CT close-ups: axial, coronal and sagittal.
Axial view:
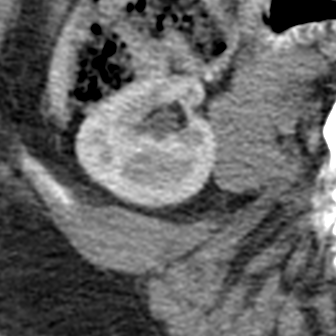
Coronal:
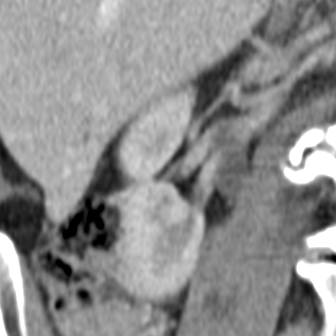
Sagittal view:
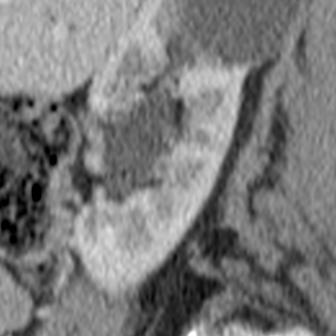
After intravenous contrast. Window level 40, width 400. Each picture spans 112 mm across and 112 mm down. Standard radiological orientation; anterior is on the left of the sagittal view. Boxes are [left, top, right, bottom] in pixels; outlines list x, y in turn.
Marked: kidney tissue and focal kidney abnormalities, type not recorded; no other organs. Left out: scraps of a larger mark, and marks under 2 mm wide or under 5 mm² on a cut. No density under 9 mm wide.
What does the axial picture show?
Right kidney tissue: outline [156, 71, 167, 71, 171, 76, 181, 76, 186, 79, 191, 79, 202, 87, 203, 103, 200, 107, 200, 113, 208, 121, 210, 132, 213, 137, 213, 169, 205, 179, 200, 192, 189, 198, 175, 200, 171, 205, 136, 205, 132, 200, 123, 200, 119, 198, 111, 190, 103, 187, 100, 182, 97, 182, 91, 175, 84, 171, 84, 166, 79, 161, 79, 153, 76, 150, 76, 140, 81, 132, 84, 121, 89, 119, 92, 108, 95, 105, 103, 100, 109, 99, 113, 95, 119, 94, 123, 87, 128, 87, 142, 79, 149, 79].
- Lesion of the right kidney, at [185, 85, 199, 99]; smaller than 5 mm in this plane.
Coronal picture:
Right kidney tissue: outline [165, 88, 190, 89, 192, 93, 192, 110, 187, 132, 166, 168, 158, 172, 158, 180, 160, 182, 171, 183, 177, 193, 188, 204, 190, 208, 187, 219, 188, 222, 193, 223, 196, 221, 196, 211, 202, 214, 205, 220, 205, 236, 201, 247, 200, 258, 196, 262, 193, 276, 181, 294, 167, 300, 139, 300, 122, 287, 109, 259, 120, 232, 120, 216, 114, 201, 117, 191, 123, 185, 123, 176, 118, 163, 118, 145, 121, 140, 121, 135, 129, 126, 137, 111, 145, 106, 160, 90].
The right kidney has a lesion of 0.6 x 0.5 cm, medial part, at [184, 204, 201, 226].
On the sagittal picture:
Right kidney tissue: outline [144, 0, 177, 0, 177, 28, 180, 37, 185, 43, 191, 44, 196, 48, 204, 49, 205, 56, 215, 57, 223, 62, 238, 62, 244, 65, 248, 65, 254, 62, 256, 67, 247, 78, 239, 99, 233, 138, 224, 164, 217, 175, 210, 197, 206, 204, 200, 208, 189, 231, 183, 236, 182, 240, 169, 257, 164, 259, 151, 275, 139, 285, 120, 295, 109, 295, 102, 291, 95, 284, 94, 280, 87, 275, 76, 249, 73, 234, 76, 230, 79, 218, 83, 213, 87, 214, 85, 221, 93, 223, 96, 221, 99, 213, 97, 207, 105, 206, 111, 214, 115, 214, 128, 199, 138, 192, 143, 192, 147, 188, 156, 187, 159, 184, 159, 171, 169, 159, 170, 152, 180, 135, 184, 113, 182, 102, 177, 92, 185, 69, 191, 60, 181, 52, 171, 47, 158, 64, 144, 77, 145, 82, 142, 85, 122, 94, 114, 105, 103, 115, 96, 115, 90, 109, 91, 91, 96, 81, 102, 59] (cut off by the picture's edge).
The right kidney has a lesion of 0.6 x 0.5 cm, anterior lower pole, at [82, 204, 102, 226].
Right renal lesion, at [174, 0, 300, 67]; cut off by the picture's edge.
Axial [185, 85, 199, 99], coronal [184, 204, 201, 226] and sagittal [82, 204, 102, 226] show the same lesion: right kidney, anteromedial lower pole.